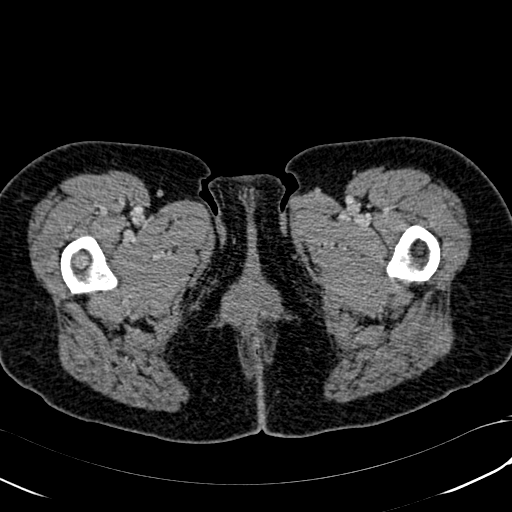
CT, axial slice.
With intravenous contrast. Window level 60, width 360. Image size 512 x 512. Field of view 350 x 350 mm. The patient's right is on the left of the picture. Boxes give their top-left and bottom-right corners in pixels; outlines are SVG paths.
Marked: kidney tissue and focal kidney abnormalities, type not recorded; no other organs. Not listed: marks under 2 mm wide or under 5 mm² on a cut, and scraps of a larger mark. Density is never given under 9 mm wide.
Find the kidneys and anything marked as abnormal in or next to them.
This slice is about 22 cm below the level of the kidneys and shows no kidney.